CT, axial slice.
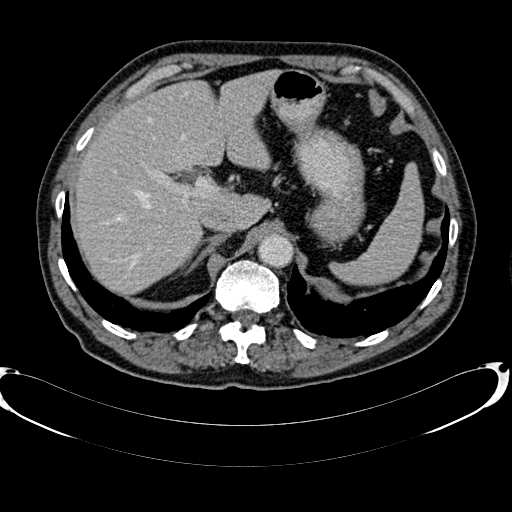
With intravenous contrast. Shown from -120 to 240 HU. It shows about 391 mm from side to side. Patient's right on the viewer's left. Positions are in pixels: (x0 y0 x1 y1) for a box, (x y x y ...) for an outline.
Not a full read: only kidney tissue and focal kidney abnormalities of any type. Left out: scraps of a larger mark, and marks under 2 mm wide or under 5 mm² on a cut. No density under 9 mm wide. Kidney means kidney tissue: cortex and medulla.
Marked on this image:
The slice lies above the level of the kidneys, by less than 3 cm; no kidney tissue is cut.